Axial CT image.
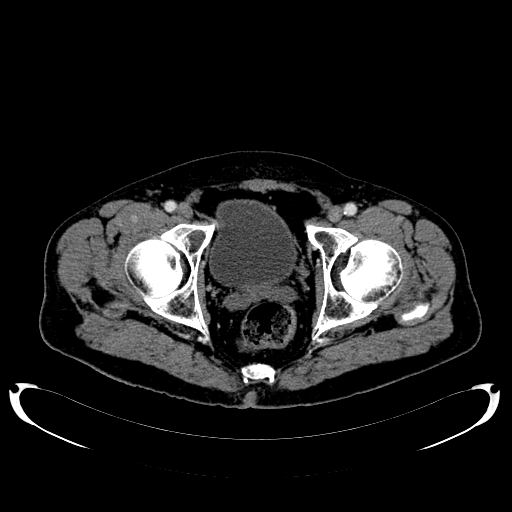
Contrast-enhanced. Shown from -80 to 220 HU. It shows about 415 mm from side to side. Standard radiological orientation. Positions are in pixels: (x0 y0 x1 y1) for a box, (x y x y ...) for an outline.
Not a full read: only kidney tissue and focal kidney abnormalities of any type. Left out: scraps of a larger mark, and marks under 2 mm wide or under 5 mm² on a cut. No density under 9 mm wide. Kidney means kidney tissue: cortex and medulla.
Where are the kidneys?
The slice lies below the level of the kidneys, by roughly 18 cm; no kidney tissue is cut.
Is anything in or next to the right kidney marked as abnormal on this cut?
No.
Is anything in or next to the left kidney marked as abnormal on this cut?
No.